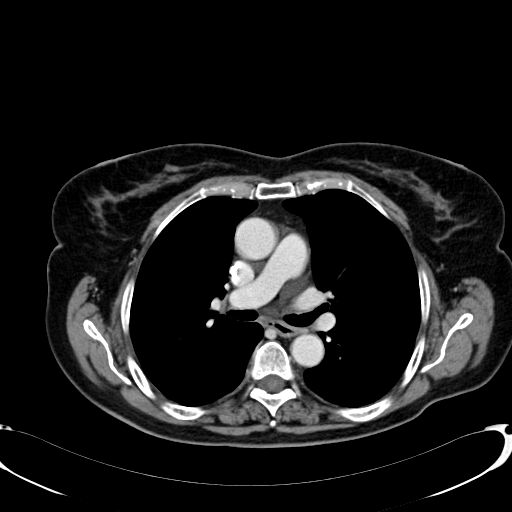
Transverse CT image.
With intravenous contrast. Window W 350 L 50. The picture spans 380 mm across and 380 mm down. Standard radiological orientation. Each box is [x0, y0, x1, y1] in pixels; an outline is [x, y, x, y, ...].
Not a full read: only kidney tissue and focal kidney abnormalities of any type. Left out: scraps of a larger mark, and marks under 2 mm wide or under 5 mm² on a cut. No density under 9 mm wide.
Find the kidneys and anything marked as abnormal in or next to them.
No kidney is on this slice, which lies roughly 15 cm above the level of the kidneys.